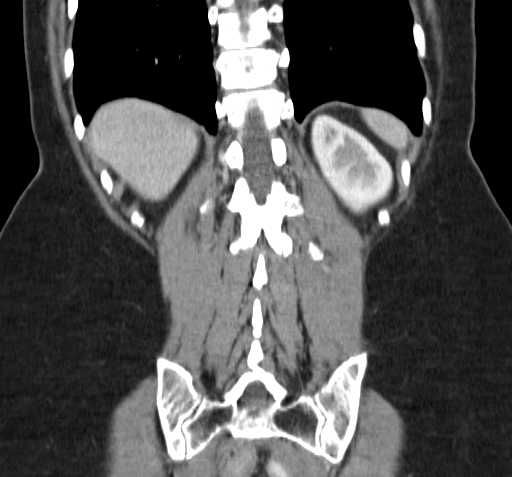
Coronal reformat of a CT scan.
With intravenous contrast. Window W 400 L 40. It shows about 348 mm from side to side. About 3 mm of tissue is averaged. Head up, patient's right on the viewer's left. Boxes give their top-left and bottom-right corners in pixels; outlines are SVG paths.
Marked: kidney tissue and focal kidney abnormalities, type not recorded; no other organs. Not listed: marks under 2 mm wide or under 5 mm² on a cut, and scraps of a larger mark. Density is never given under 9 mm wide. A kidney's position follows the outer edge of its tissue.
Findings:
The right kidney is not seen on this cut. Left kidney tissue: x1=311 y1=112 x2=394 y2=213.
The left kidney shows no marked focal lesion here.